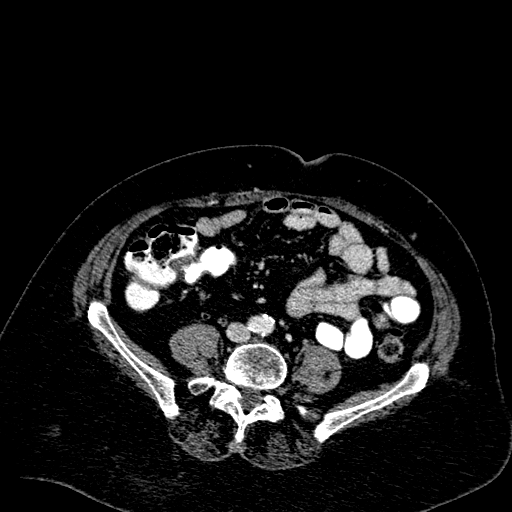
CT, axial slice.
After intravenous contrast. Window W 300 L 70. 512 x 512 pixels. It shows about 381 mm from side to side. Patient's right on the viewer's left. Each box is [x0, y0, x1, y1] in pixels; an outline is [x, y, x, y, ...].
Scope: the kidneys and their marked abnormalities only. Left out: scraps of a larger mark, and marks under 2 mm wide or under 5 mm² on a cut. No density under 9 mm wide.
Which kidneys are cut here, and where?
The slice lies below the level of the kidneys, by roughly 3 cm; no kidney tissue is cut.
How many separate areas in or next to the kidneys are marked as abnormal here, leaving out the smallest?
None.